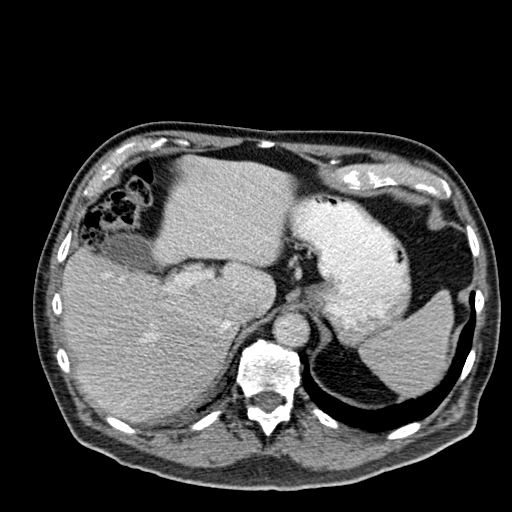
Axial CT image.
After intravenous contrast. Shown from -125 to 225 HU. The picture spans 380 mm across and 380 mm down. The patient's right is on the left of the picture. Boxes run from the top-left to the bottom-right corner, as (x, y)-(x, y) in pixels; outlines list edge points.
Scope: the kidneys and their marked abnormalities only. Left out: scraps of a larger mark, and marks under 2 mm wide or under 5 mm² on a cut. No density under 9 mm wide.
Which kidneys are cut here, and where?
No kidney is on this slice, which lies about 3 cm above the level of the kidney.
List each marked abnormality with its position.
None.